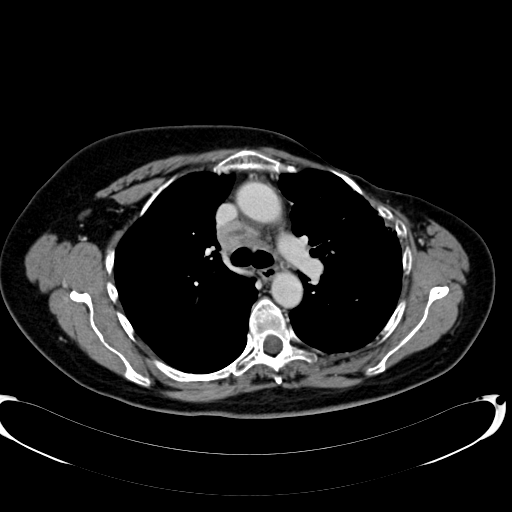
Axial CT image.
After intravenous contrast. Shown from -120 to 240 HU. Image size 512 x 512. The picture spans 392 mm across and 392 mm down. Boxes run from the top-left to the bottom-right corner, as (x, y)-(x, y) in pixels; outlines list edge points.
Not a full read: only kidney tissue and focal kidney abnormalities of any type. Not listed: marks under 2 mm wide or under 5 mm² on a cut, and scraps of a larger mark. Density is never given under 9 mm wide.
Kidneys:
The slice lies above the level of the kidneys, by roughly 18 cm; no kidney tissue is cut.